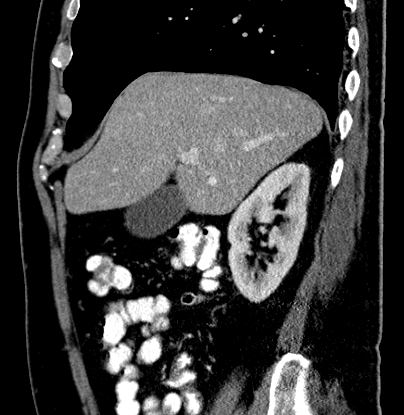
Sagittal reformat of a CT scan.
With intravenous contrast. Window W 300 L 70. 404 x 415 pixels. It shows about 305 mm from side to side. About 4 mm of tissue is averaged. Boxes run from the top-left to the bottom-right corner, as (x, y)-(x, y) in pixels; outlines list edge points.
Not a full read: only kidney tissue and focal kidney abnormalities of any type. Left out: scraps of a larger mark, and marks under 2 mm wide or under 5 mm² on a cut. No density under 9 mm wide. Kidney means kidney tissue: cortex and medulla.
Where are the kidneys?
Right kidney tissue: (225, 161)-(312, 305).
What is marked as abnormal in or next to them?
The right kidney shows no marked lesion here.